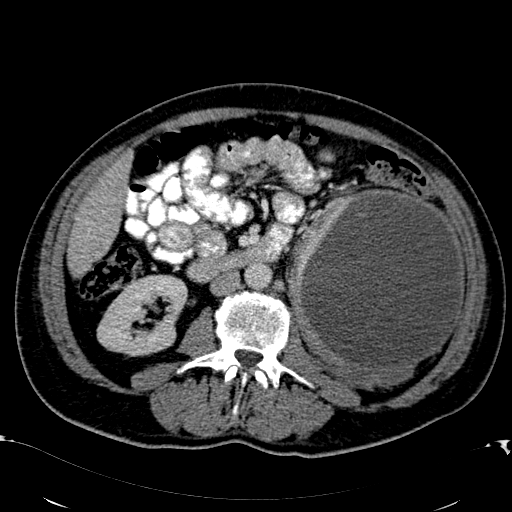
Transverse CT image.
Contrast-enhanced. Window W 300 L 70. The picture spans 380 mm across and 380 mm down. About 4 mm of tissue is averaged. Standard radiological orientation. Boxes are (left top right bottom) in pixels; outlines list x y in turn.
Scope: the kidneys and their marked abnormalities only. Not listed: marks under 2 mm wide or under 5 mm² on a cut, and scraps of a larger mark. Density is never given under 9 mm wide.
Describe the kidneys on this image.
Right kidney tissue: outline (154 275 176 276 185 283 187 288 186 302 184 304 182 312 178 316 177 322 175 323 174 342 170 346 167 346 166 348 159 350 158 352 144 354 116 353 104 347 97 339 96 330 100 322 100 324 101 324 107 310 115 299 129 285 140 279). Left kidney tissue: outline (347 194 354 195 350 203 343 209 340 216 331 226 324 238 310 256 310 259 306 263 301 282 301 295 304 301 306 314 311 324 316 329 324 342 336 354 365 371 374 373 407 371 401 379 393 385 363 385 331 369 319 358 305 340 297 324 292 309 290 294 290 275 301 241 323 206 330 201).
- 137 x 124 mm focal lesion of the left kidney, outline (362 192 411 193 435 205 445 213 448 221 450 222 450 225 452 226 455 236 458 240 459 239 461 246 461 254 465 263 464 293 461 302 460 312 458 312 458 317 452 334 442 349 436 355 431 356 409 371 396 371 389 373 373 373 364 371 335 354 324 343 316 330 311 325 306 315 304 302 301 296 302 276 306 262 310 258 310 255 324 237 331 225 340 215 343 208 350 202 355 194); mean about 15 HU, near water density.